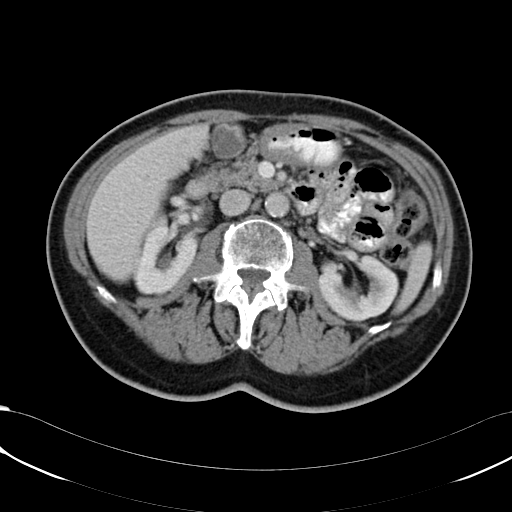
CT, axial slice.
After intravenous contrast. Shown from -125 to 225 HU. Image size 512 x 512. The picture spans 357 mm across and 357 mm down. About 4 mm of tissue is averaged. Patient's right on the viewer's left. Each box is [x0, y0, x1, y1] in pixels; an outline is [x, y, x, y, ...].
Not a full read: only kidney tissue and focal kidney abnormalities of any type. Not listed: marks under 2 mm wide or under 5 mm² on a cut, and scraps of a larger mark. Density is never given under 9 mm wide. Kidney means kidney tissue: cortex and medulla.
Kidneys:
Right kidney tissue: outline [163, 215, 168, 219, 169, 230, 174, 231, 175, 237, 171, 241, 167, 242, 163, 246, 161, 252, 159, 253, 158, 262, 156, 263, 156, 264, 158, 267, 159, 265, 165, 264, 168, 260, 171, 260, 175, 256, 178, 242, 182, 239, 186, 232, 195, 232, 196, 237, 198, 238, 198, 247, 196, 248, 195, 257, 191, 263, 191, 267, 189, 268, 188, 272, 181, 278, 179, 283, 176, 284, 171, 290, 162, 294, 143, 293, 139, 290, 138, 286, 136, 285, 136, 260, 138, 259, 139, 254, 141, 253, 143, 242, 146, 239, 146, 235, 149, 233, 153, 225]. Left kidney tissue: outline [367, 255, 374, 258, 375, 260, 380, 261, 382, 264, 386, 265, 390, 270, 392, 270, 396, 274, 397, 280, 399, 281, 399, 290, 397, 291, 393, 303, 384, 313, 380, 314, 379, 316, 368, 318, 367, 320, 363, 321, 349, 320, 348, 318, 344, 318, 336, 313, 328, 303, 326, 296, 321, 293, 321, 274, 323, 272, 336, 272, 340, 275, 341, 279, 343, 280, 344, 287, 347, 290, 349, 290, 351, 293, 356, 293, 358, 295, 365, 295, 369, 292, 371, 282, 370, 279, 360, 270, 359, 264, 363, 260, 363, 257, 366, 257].
No focal abnormality is marked in either kidney on this image.